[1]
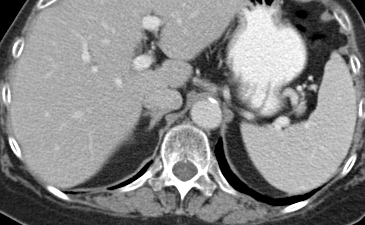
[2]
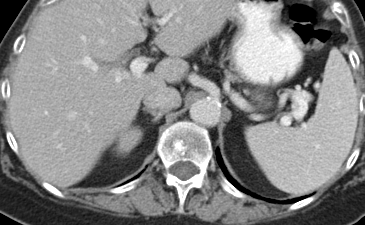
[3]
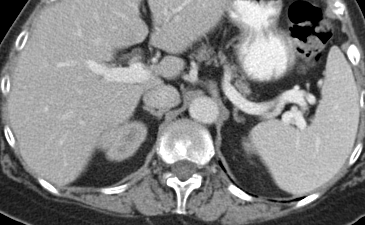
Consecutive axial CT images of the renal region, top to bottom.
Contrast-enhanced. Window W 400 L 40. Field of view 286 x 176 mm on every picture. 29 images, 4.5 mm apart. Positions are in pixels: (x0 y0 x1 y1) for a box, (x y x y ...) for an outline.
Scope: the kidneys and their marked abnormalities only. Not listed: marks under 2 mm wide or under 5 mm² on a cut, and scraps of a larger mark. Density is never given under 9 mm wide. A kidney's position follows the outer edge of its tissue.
Right kidney: first seen on image 2. No abnormality is marked on images 1 to 3.
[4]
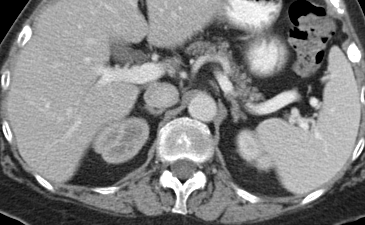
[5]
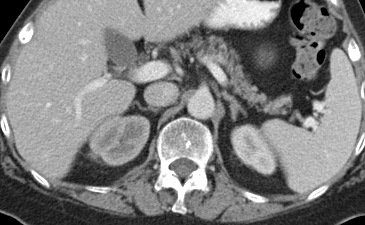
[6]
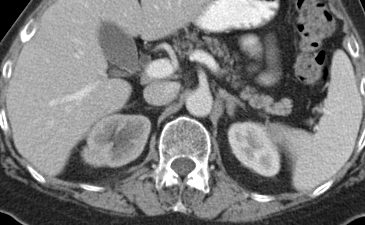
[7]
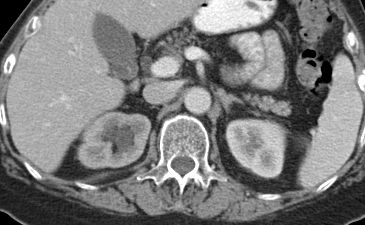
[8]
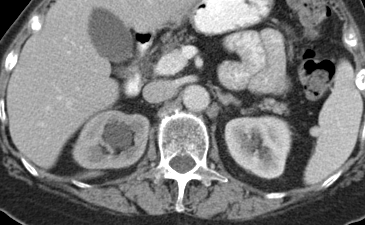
Left kidney: first seen on image 4. Image 5: right kidney (86 113 152 167) and left kidney (229 124 278 176). No abnormality is marked on images 4 to 8.
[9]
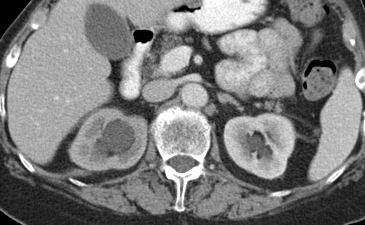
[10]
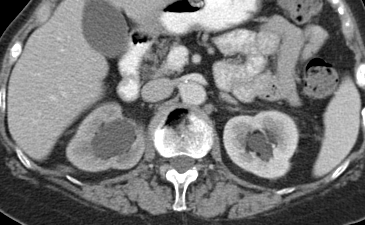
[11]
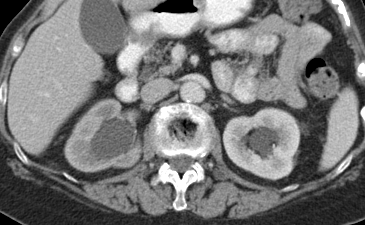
On image 9, right kidney (70 106 149 172) and left kidney (222 112 297 181). No abnormality is marked on images 9 to 11.
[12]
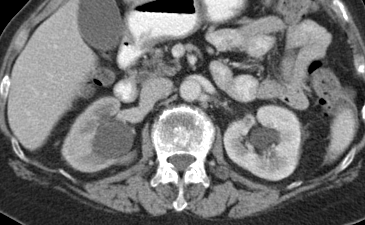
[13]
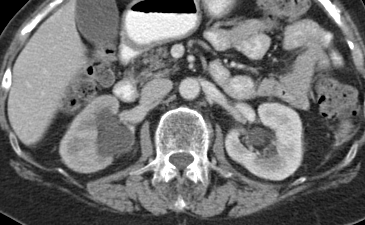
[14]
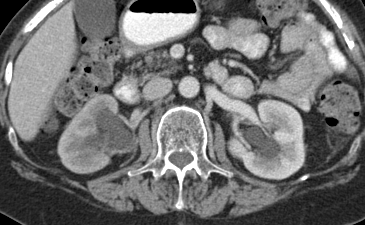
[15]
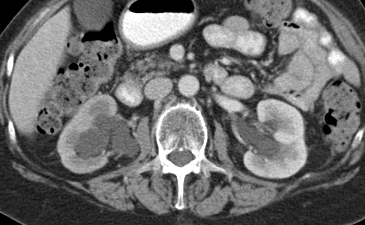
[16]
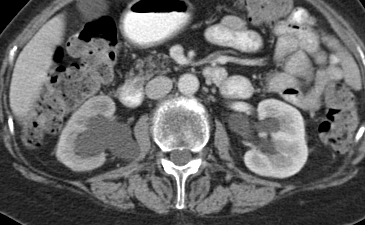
Image 14: right kidney (56 93 120 176) and left kidney (227 98 308 181). No abnormality is marked on images 12 to 16.
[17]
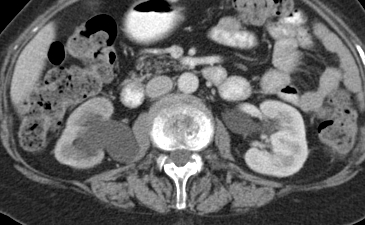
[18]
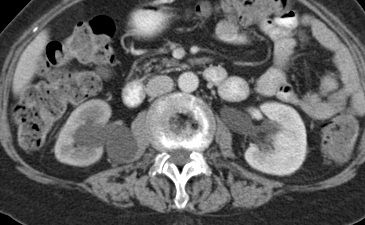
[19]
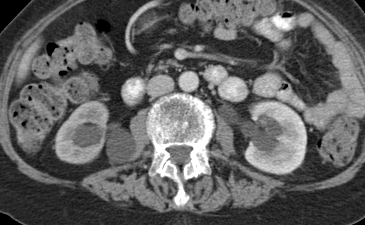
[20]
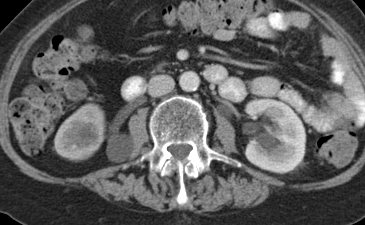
On image 20, right kidney (52 102 107 162) and left kidney (244 97 308 175). No abnormality is marked on images 17 to 20.
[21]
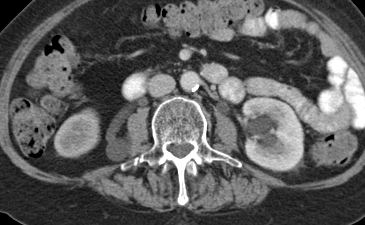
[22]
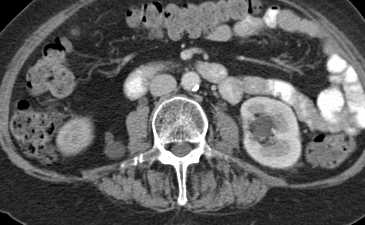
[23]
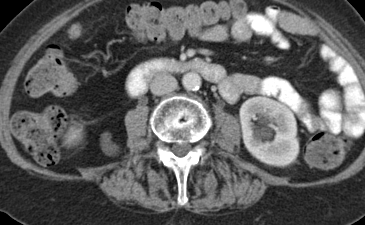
Image 21: right kidney (53 108 101 158) and left kidney (241 95 305 172). Images 21 to 23: no abnormality recorded. Right kidney: last seen on image 23.
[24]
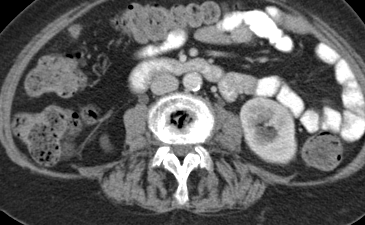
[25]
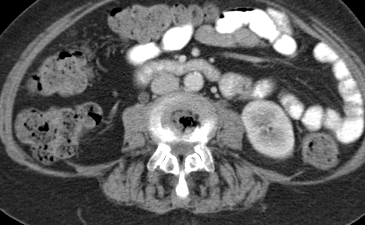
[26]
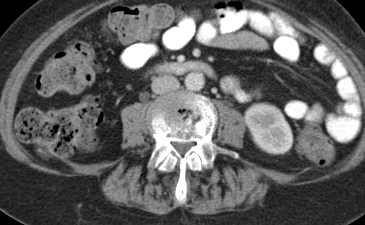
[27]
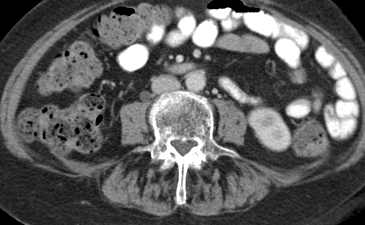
Image 26: left kidney (242 102 295 157). Images 24 to 27: no abnormality recorded.
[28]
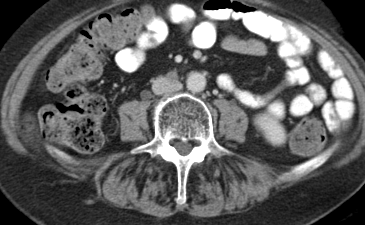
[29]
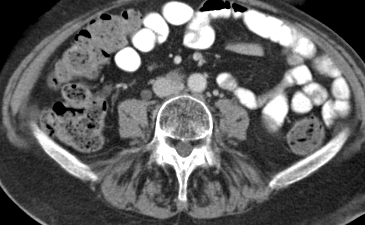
No abnormality is marked on images 28 to 29. Left kidney: last seen on image 28.
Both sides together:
Right kidney: about 11.5 cm long, about 120 mL of kidney tissue, no marked abnormalities.
Left kidney: about 12 cm long, about 180 mL of kidney tissue, no marked abnormalities.